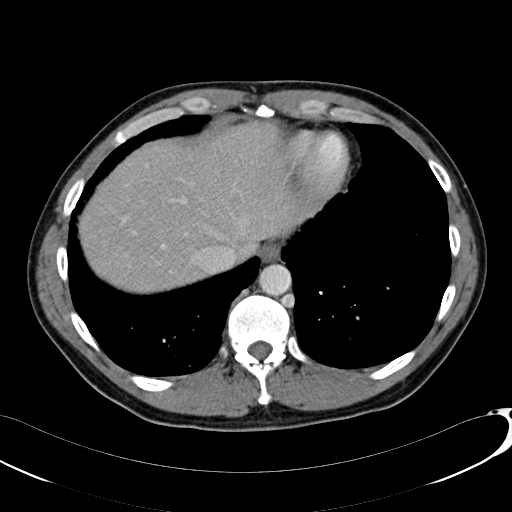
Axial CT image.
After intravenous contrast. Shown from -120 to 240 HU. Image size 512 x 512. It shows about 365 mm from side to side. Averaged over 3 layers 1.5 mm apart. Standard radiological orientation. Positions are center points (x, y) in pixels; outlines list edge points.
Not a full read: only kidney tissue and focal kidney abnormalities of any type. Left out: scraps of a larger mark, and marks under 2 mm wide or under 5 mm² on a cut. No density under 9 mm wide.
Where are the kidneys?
No kidney is on this slice, which lies about 5 cm above the level of the kidneys.
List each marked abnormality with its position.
None.